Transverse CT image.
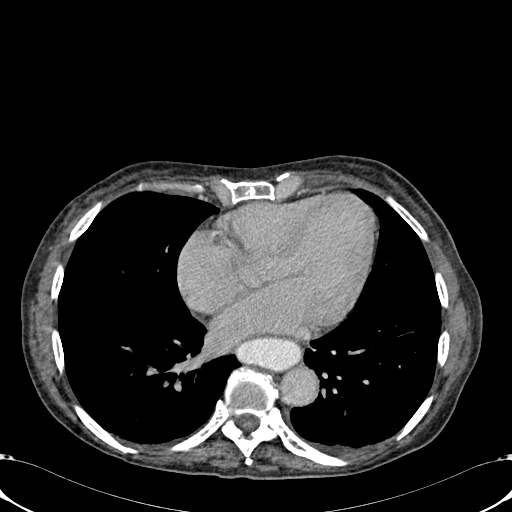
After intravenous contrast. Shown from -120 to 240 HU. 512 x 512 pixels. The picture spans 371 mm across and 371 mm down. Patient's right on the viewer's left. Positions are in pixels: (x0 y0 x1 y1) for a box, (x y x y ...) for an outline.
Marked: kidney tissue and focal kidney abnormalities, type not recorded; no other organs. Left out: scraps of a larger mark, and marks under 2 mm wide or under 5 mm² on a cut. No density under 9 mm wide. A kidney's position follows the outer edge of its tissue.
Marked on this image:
No kidney is on this slice, which lies roughly 13 cm above the level of the kidneys.